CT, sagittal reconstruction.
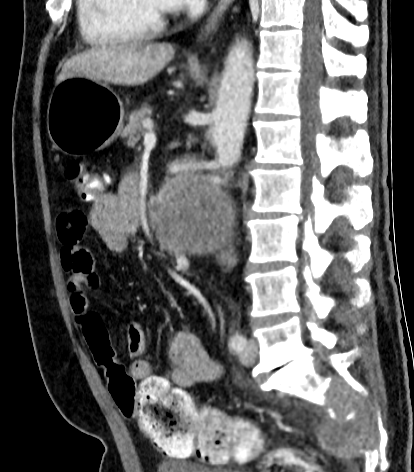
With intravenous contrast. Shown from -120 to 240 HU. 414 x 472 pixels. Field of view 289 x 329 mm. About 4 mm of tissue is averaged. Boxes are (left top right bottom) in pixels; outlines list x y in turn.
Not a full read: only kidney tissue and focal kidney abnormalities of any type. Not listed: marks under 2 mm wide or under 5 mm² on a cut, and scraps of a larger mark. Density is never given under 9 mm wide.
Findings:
The left renal parenchyma is at (171 161 202 176).
The left kidney has a focal lesion of 63 x 56 mm, outline (188 168 202 168 203 171 196 172 209 175 217 184 223 194 229 199 228 201 230 204 231 213 228 217 230 219 228 226 230 228 226 234 225 243 223 247 216 254 204 251 186 252 163 245 160 241 158 227 154 220 150 217 152 212 151 205 155 202 153 199 161 194 170 176 172 174 186 173 187 173 183 170); attenuation near 60 HU, lower than the kidney tissue beside it (about 125 HU). Focal lesion of the left kidney, 18 x 5 mm, at (172 156 201 165).
Summary: two separate marked areas, the largest 63 x 56 mm on the left.